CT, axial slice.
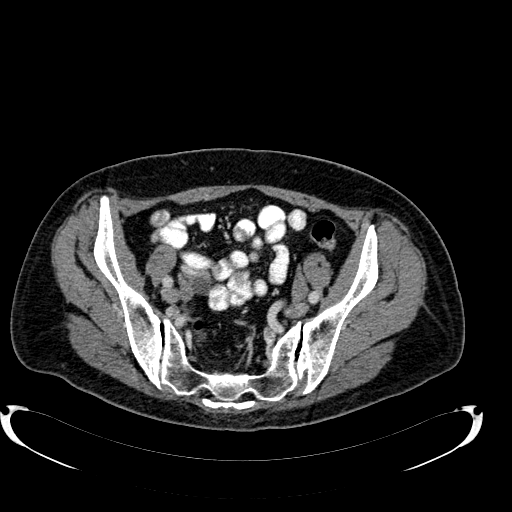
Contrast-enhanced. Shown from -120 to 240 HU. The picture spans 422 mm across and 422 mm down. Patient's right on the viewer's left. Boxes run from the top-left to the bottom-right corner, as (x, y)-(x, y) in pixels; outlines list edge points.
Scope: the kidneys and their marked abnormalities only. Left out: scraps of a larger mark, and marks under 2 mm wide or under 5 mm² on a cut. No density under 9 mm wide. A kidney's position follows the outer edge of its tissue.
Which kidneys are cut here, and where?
No kidney is on this slice, which lies about 10 cm below the level of the kidneys.
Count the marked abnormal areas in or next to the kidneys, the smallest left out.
None.